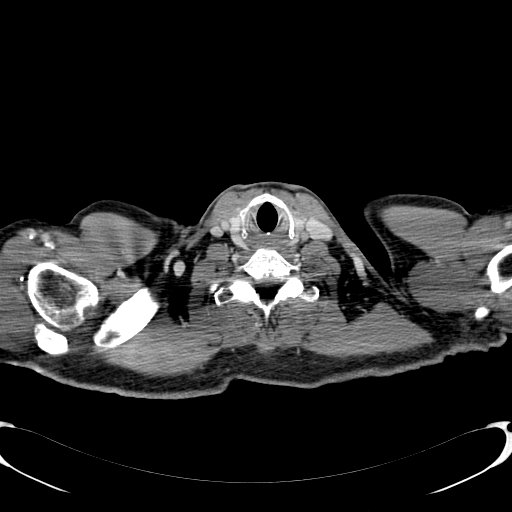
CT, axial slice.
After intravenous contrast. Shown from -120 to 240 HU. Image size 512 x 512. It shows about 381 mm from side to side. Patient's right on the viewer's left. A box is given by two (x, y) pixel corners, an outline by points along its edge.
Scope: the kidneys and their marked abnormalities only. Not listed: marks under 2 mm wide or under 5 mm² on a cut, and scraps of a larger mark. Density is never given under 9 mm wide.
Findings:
No kidney is on this slice, which lies about 30 cm above the level of the kidneys.